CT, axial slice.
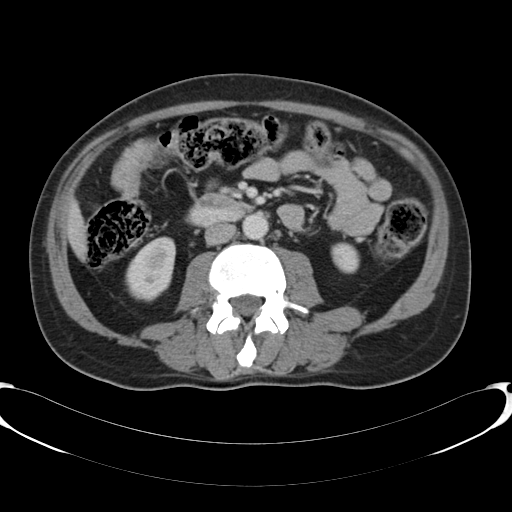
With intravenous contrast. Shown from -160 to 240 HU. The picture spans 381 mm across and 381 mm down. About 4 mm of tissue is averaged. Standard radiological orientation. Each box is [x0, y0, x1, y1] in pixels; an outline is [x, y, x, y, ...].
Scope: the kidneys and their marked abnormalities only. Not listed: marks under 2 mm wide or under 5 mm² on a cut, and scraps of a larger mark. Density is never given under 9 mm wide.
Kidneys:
Right kidney tissue: outline [157, 238, 169, 238, 175, 243, 176, 254, 175, 263, 173, 264, 171, 281, 169, 282, 168, 288, 155, 300, 140, 300, 139, 298, 134, 297, 130, 293, 128, 283, 126, 282, 126, 271, 128, 270, 130, 262, 140, 252, 140, 250, 143, 249, 148, 243, 154, 241]; the slice crosses its lower third. Left kidney tissue: outline [336, 243, 348, 243, 349, 245, 355, 247, 355, 249, 360, 257, 359, 269, 355, 273, 344, 273, 333, 262, 332, 247], cut through its lower third.
No focal lesion is recorded in either kidney on this cut.